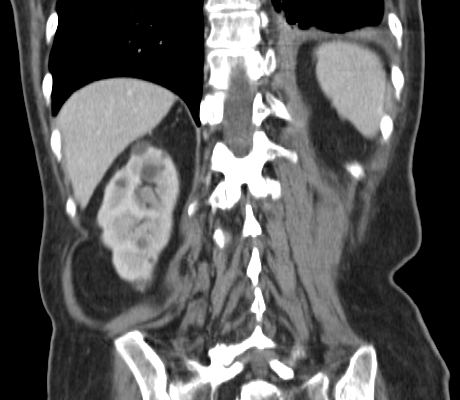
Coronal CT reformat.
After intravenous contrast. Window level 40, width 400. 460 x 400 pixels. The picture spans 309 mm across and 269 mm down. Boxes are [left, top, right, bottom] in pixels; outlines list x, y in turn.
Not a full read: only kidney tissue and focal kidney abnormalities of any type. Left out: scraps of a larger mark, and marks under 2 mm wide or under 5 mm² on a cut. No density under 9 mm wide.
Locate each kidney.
Right kidney tissue: outline [149, 144, 152, 144, 154, 147, 162, 148, 162, 156, 164, 158, 171, 155, 171, 159, 177, 173, 178, 194, 173, 209, 172, 228, 168, 241, 157, 260, 156, 261, 153, 259, 150, 259, 148, 261, 150, 263, 154, 264, 154, 271, 149, 287, 141, 288, 136, 285, 133, 286, 127, 283, 118, 274, 118, 271, 114, 264, 112, 251, 105, 245, 104, 242, 100, 224, 100, 212, 106, 188, 114, 175, 126, 164, 131, 155, 140, 156, 146, 151]. The left kidney is not seen on this cut.
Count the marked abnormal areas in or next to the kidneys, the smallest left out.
Six.
The right kidney has a lesion of 6 mm, lateral upper pole, at [116, 178, 127, 188].
The right kidney has a lesion of 14 mm, upper pole, at [130, 140, 150, 157]; attenuation near 20 HU, close to water in density.
8 mm lesion of the right kidney, at [136, 236, 148, 250].
Lesion of the right kidney, at [140, 164, 163, 183]; only its edge is cut here.
Right renal lesion, at [147, 258, 155, 265]; under 5 mm on this cut.
Lesion of the right kidney, medial upper pole, 6 mm, at [160, 148, 169, 159].